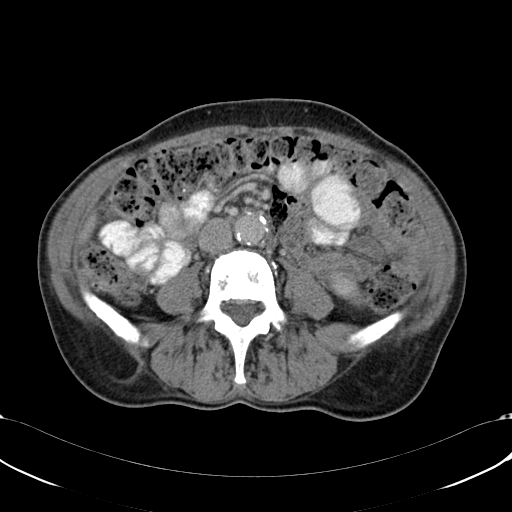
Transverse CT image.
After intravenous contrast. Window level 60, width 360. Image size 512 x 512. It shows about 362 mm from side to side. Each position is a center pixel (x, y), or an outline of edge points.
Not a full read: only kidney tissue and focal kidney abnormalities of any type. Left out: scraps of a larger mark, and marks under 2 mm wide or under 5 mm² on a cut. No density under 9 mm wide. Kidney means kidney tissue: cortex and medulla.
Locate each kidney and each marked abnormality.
The right kidney is not seen on this cut. Left kidney tissue: outline (336, 277) (347, 277) (354, 282) (360, 292) (360, 301) (348, 301) (339, 297) (332, 288) (332, 281), at the level of its lower pole.
No focal abnormality is marked in the left kidney on this image.